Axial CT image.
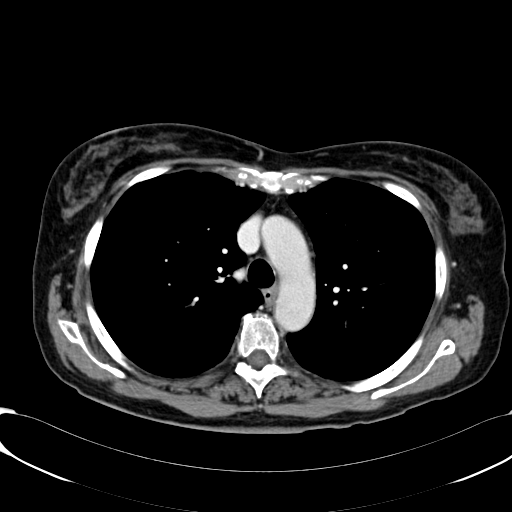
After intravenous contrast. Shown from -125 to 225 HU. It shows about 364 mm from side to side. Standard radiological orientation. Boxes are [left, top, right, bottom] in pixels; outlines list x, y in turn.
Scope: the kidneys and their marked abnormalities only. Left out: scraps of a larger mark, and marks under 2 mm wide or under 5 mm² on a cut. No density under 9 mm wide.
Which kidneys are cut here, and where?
This slice is about 20 cm above the level of the kidneys and shows no kidney.
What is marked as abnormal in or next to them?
None.